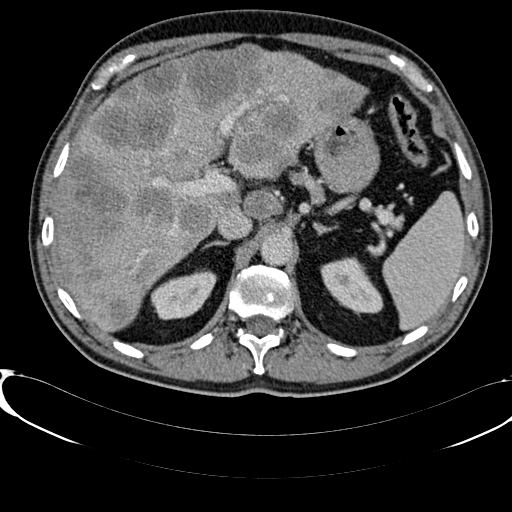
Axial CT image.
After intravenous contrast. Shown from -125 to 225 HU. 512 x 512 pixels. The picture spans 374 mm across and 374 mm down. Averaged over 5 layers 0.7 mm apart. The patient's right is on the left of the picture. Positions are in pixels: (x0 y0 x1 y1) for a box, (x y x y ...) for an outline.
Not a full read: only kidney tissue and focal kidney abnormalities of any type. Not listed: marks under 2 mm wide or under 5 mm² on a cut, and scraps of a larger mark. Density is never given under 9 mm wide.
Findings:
The right renal parenchyma is at (150 270 218 321); the slice crosses its upper pole. Left kidney tissue: (320 257 384 315); the slice crosses its upper pole.
No focal abnormality is marked in the left kidney on this image.